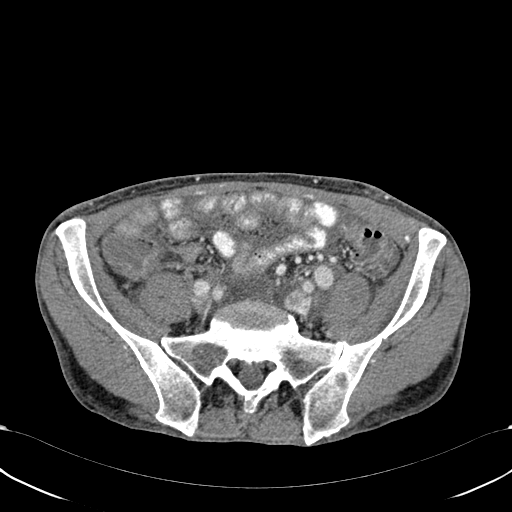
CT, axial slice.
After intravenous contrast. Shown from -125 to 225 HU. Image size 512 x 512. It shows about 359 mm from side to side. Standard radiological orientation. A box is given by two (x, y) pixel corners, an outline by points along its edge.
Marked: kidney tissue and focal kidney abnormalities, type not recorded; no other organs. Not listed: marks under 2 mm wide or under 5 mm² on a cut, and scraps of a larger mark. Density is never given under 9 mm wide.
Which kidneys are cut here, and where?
This slice is about 6 cm below the level of the kidney and shows no kidney.
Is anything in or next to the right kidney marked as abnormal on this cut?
No.
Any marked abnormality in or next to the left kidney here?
No.